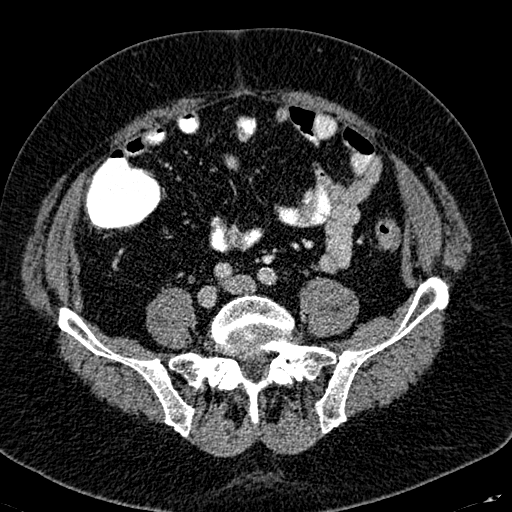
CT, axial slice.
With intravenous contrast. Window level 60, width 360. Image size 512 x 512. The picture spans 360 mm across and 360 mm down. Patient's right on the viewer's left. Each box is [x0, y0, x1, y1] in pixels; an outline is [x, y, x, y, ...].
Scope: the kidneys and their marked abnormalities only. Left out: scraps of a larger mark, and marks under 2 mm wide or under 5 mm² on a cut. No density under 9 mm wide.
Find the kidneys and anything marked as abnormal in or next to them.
No kidney is on this slice, which lies about 6 cm below the level of the kidneys.